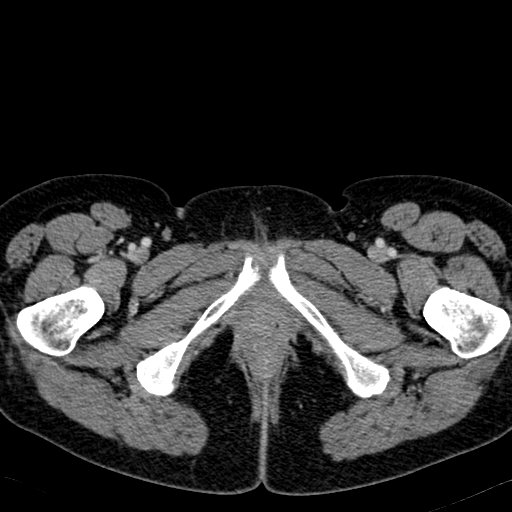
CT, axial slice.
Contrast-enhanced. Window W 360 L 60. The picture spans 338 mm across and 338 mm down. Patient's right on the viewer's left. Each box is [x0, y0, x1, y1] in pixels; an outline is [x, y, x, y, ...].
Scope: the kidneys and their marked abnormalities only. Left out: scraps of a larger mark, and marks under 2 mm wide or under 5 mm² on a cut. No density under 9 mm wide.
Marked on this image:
The slice lies below the level of the kidneys, by about 21 cm; no kidney tissue is cut.